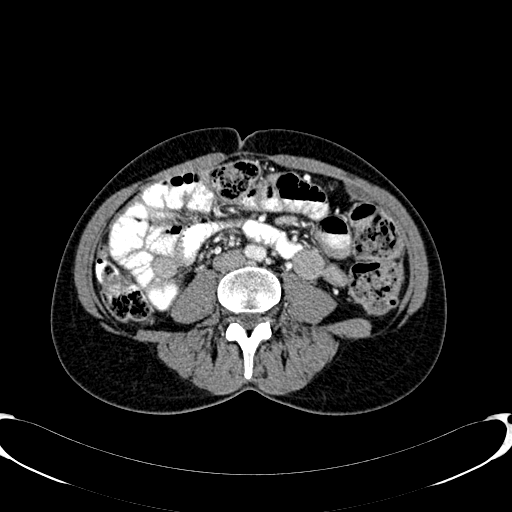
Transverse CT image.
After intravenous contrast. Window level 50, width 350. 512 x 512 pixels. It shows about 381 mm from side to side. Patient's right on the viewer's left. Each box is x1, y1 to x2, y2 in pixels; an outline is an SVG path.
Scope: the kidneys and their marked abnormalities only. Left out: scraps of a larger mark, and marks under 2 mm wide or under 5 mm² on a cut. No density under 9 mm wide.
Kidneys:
No kidney is on this slice, which lies less than 3 cm below the level of the kidneys.